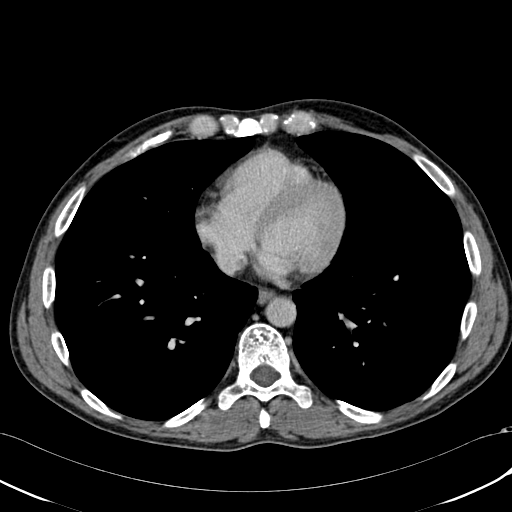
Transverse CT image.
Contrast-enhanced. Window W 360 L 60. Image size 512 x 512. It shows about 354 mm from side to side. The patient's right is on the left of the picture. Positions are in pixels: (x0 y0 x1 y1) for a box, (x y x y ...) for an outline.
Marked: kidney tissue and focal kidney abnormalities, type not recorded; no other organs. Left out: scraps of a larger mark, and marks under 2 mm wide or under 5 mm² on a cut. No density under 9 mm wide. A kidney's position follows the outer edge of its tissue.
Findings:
This slice is about 10 cm above the level of the kidneys and shows no kidney.